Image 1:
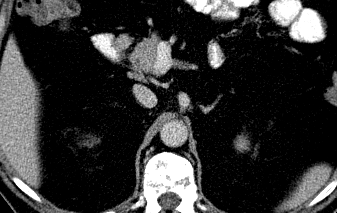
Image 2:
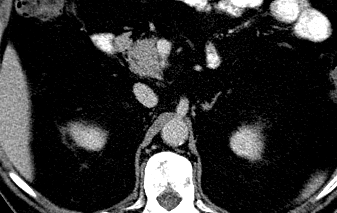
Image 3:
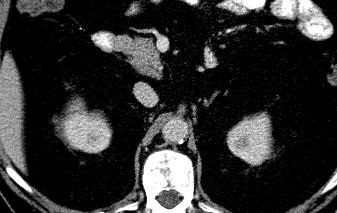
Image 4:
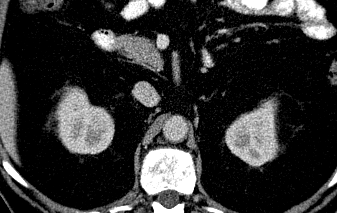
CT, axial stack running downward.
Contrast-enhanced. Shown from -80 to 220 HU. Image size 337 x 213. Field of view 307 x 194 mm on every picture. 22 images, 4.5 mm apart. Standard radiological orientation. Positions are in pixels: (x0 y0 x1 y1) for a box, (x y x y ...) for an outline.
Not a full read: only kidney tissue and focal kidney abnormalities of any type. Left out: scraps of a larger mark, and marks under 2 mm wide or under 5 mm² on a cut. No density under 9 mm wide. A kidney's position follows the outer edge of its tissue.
Left kidney: first seen on image 1. Right kidney: first seen on image 2. On image 4, right kidney (55 86 116 156) and left kidney (223 98 280 168). Images 1 to 4: no focal abnormality recorded.
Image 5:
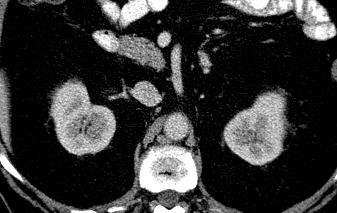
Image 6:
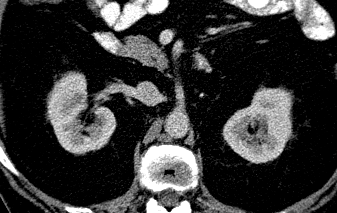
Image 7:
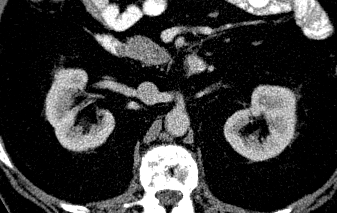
On image 5, right kidney (50 77 118 157) and left kidney (221 91 289 167). A focal abnormality on the right continues beyond image 7.
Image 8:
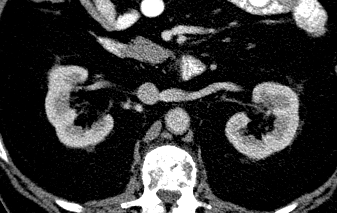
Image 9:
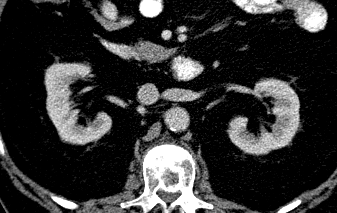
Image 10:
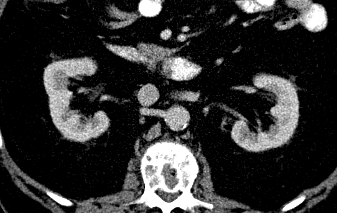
Image 9: right kidney (43 61 113 148) and left kidney (226 76 302 156). Focal abnormality of the right kidney, 10 mm, on images 7 to 9, widest on image 8 at (83 143 97 154).
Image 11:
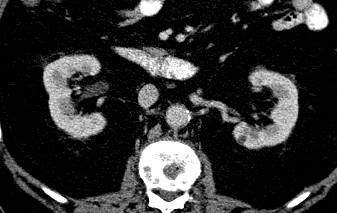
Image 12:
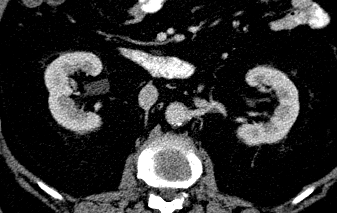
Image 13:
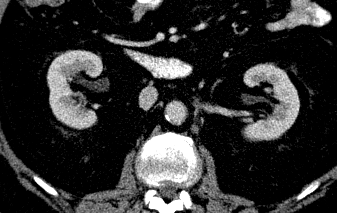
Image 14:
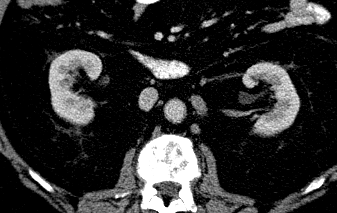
On image 12, right kidney (43 50 105 135) and left kidney (235 65 302 148). 9 mm focal abnormality of the left kidney, on image 11 at (237 134 247 145).
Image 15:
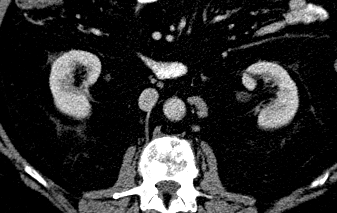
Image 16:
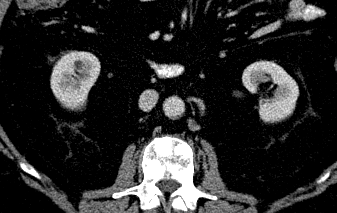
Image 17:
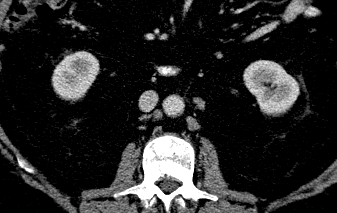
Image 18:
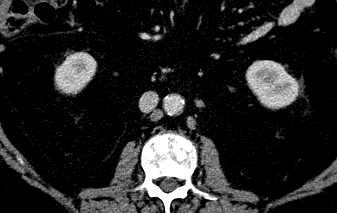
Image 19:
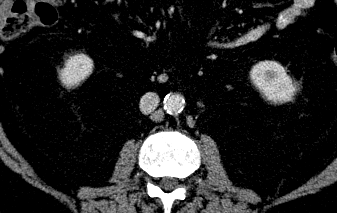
Image 18: right kidney (53 50 99 97) and left kidney (245 58 301 110). The right kidney has a focal abnormality of 9 mm, on images 15 to 17, widest on image 16 at (73 59 84 70).
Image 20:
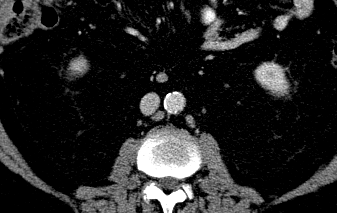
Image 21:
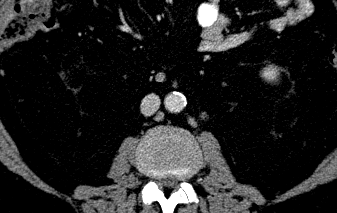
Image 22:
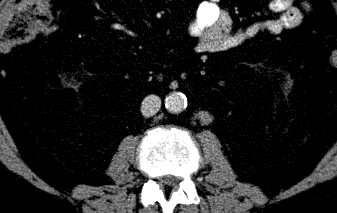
On image 21, left kidney (258 65 281 85). Images 20 to 22: no focal abnormality recorded. Right kidney: last seen on image 20. Left kidney: last seen on image 21.
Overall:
Right kidney: about 160 mL of kidney tissue, two marked focal abnormalities.
Left kidney: about 160 mL of kidney tissue, one marked focal abnormality.